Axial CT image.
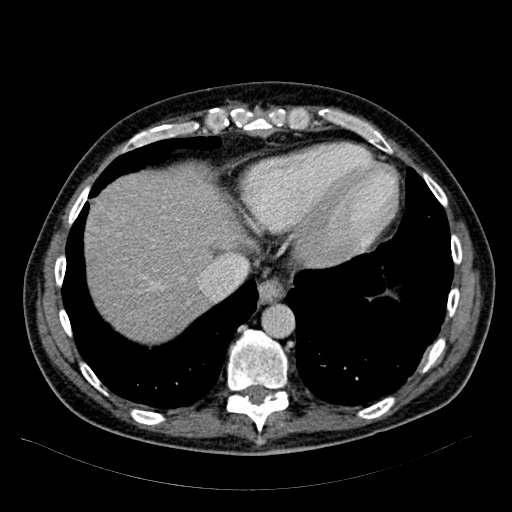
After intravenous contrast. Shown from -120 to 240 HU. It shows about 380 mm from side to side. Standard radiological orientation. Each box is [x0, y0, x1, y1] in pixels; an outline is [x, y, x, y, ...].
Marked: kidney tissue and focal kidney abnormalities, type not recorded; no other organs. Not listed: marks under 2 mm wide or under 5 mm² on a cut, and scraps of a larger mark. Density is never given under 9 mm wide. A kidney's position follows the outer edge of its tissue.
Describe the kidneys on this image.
No kidney is on this slice, which lies about 5 cm above the level of the kidneys.